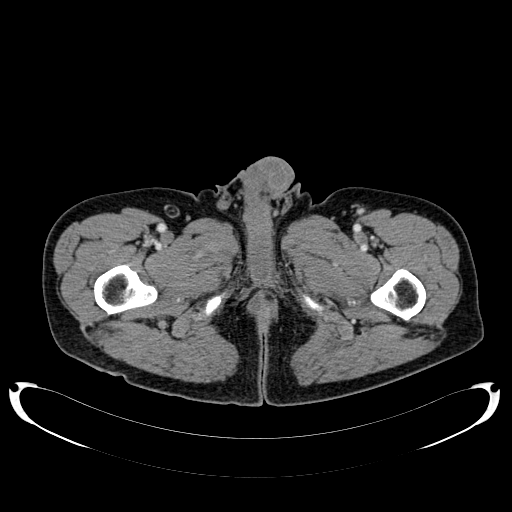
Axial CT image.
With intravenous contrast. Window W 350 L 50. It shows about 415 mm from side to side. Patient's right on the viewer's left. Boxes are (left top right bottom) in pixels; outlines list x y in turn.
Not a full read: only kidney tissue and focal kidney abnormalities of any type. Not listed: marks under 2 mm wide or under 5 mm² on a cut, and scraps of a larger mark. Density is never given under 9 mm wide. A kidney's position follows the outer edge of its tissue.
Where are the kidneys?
No kidney is on this slice, which lies roughly 25 cm below the level of the kidneys.
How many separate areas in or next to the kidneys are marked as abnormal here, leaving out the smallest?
None.